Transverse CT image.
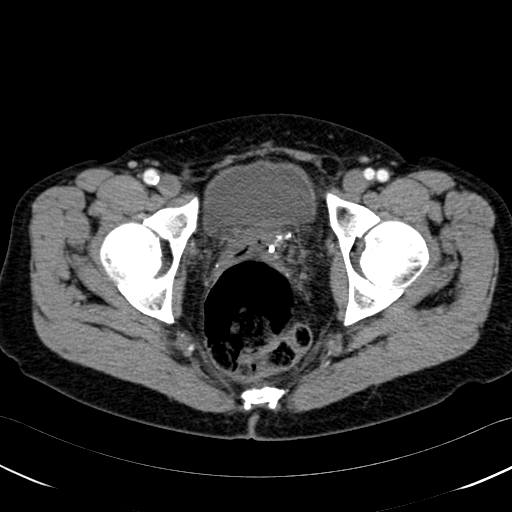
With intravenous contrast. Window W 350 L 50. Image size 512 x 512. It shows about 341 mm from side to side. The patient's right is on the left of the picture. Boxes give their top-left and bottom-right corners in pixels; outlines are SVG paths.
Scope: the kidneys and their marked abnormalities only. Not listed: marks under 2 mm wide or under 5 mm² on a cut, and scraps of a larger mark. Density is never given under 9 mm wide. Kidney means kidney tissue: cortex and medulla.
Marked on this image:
The slice lies below the level of the kidneys, by roughly 18 cm; no kidney tissue is cut.